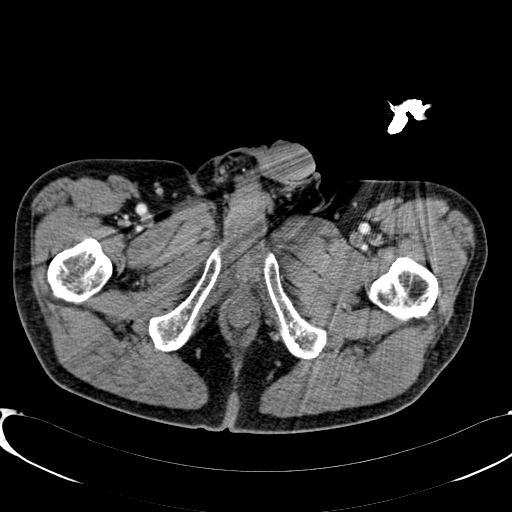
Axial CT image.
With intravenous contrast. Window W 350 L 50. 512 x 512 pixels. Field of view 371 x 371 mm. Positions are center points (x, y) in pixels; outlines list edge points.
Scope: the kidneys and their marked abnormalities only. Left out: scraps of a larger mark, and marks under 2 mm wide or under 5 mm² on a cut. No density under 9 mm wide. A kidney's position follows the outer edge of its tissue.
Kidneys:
No kidney is on this slice, which lies roughly 23 cm below the level of the kidneys.